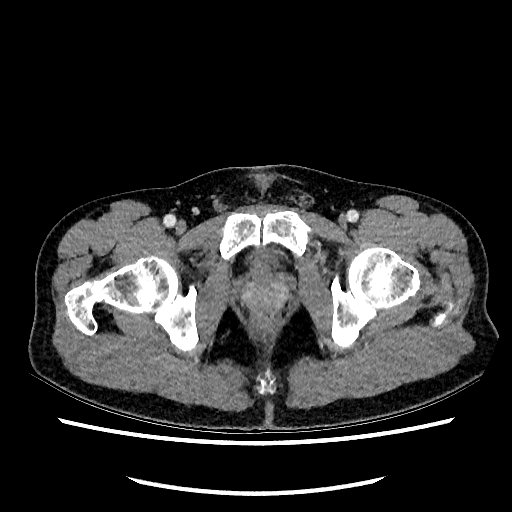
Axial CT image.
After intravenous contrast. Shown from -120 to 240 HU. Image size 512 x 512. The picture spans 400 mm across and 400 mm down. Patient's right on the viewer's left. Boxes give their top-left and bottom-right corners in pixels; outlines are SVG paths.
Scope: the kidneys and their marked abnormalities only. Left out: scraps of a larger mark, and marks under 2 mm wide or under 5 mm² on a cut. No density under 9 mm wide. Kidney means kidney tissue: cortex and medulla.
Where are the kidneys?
No kidney is on this slice, which lies about 20 cm below the level of the kidneys.
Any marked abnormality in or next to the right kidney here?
No.
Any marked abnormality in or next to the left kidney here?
No.